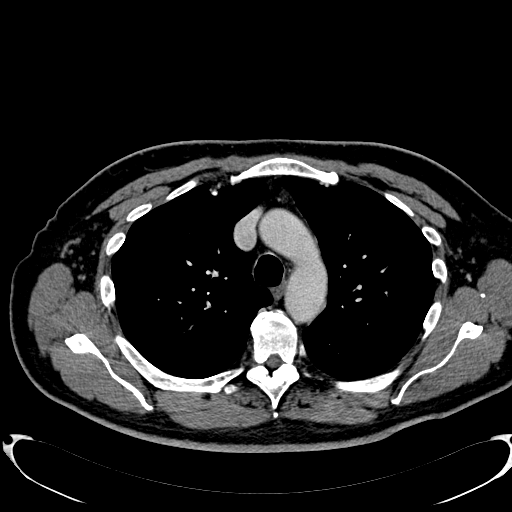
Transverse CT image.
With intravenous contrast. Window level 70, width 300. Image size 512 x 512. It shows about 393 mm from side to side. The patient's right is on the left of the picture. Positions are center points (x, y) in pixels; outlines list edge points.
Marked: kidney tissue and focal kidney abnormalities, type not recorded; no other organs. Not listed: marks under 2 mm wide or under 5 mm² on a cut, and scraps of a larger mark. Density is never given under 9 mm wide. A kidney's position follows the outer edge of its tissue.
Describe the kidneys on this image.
This slice is about 22 cm above the level of the kidneys and shows no kidney.